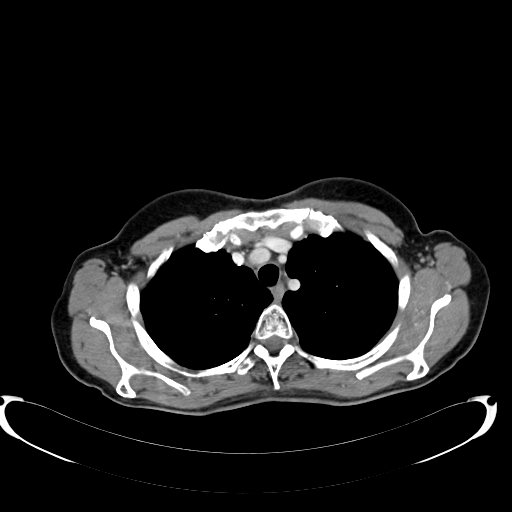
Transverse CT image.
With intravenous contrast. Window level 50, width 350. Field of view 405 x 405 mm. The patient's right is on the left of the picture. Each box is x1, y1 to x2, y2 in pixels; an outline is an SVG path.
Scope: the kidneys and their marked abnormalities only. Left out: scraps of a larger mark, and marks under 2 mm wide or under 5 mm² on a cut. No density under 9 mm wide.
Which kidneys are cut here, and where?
This slice is about 22 cm above the level of the kidney and shows no kidney.
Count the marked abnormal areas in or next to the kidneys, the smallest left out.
None.